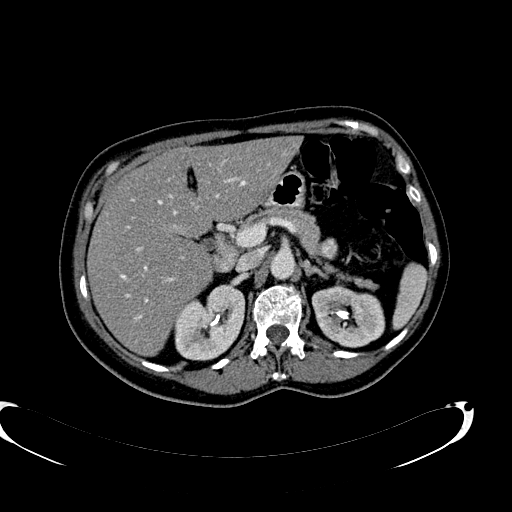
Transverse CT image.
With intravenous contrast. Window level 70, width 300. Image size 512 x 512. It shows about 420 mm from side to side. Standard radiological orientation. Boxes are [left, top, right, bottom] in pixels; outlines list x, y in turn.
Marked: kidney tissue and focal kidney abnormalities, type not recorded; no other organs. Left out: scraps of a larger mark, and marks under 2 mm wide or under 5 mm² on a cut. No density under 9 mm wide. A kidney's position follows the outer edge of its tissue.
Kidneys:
Right kidney tissue: [173, 284, 247, 362]. Left kidney tissue: [310, 284, 387, 350]; the slice crosses its upper pole.
No focal abnormality is recorded in either kidney on this cut.